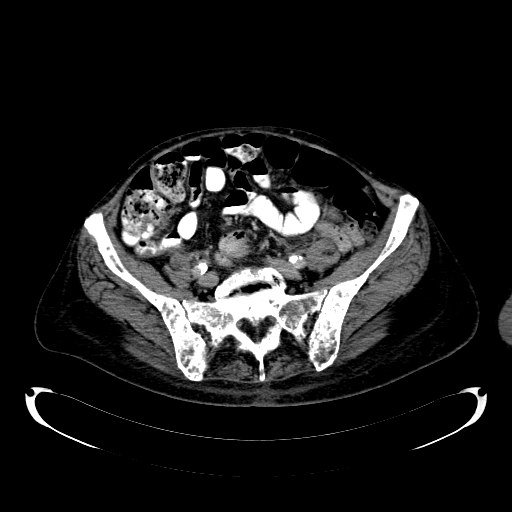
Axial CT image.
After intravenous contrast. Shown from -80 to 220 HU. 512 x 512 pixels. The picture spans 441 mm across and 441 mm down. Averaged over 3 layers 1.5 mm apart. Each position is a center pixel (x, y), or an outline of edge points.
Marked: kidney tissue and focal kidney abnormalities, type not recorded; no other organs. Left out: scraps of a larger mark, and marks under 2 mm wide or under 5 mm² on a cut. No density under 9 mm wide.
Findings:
This slice is less than 3 cm below the level of the kidneys and shows no kidney.